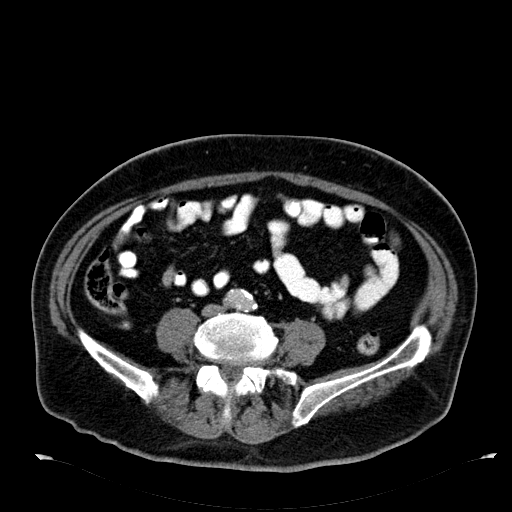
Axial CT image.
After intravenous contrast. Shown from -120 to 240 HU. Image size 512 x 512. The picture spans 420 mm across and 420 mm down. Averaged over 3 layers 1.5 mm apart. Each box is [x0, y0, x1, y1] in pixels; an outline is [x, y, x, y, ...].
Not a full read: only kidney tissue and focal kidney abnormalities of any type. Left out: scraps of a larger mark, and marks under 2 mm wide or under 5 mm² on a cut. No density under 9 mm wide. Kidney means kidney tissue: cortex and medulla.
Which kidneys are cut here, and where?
No kidney is on this slice, which lies about 6 cm below the level of the kidneys.
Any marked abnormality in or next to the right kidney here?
No.
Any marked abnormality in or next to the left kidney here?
No.